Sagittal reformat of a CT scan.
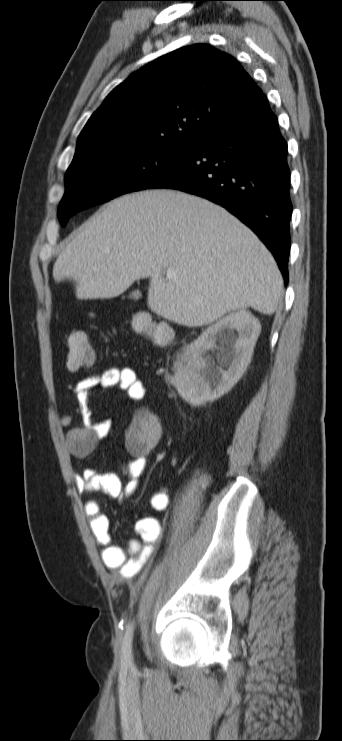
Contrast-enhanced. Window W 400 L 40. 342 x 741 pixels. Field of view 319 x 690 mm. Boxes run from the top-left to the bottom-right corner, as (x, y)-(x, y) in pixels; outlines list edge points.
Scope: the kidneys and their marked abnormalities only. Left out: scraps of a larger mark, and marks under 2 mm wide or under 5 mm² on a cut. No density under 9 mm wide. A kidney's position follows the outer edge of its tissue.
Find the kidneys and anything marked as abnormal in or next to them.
Right kidney tissue: outline (240, 310) (250, 312) (260, 323) (260, 332) (254, 348) (252, 350) (251, 359) (247, 368) (247, 372) (243, 374) (240, 380) (226, 393) (211, 403) (204, 406) (189, 405) (182, 398) (175, 386) (171, 383) (173, 372) (176, 367) (186, 368) (193, 366) (187, 364) (189, 361) (185, 357) (178, 357) (180, 351) (186, 345) (192, 343) (202, 332) (211, 327) (215, 322) (217, 322) (230, 313).
Right renal lesion, at (172, 356)-(196, 369); only its edge is cut here.